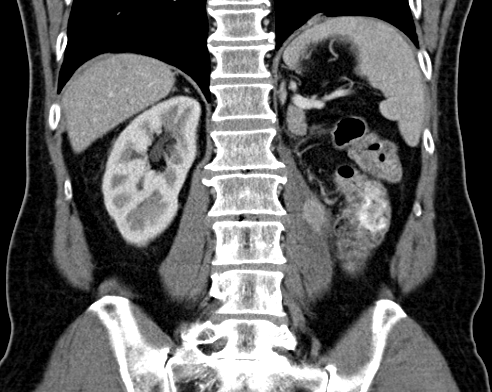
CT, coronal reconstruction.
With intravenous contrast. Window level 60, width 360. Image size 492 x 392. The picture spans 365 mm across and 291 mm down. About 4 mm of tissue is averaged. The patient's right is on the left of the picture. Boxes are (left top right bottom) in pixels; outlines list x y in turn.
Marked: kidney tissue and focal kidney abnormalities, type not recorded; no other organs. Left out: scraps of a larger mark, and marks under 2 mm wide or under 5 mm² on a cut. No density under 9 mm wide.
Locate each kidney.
Right kidney (100 94 202 245). The left kidney is absent.
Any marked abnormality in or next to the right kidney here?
No. The right kidney shows no marked focal abnormality here.
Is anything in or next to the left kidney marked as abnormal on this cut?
No.